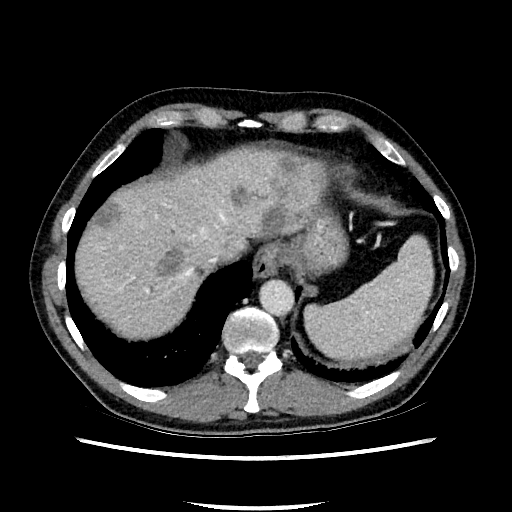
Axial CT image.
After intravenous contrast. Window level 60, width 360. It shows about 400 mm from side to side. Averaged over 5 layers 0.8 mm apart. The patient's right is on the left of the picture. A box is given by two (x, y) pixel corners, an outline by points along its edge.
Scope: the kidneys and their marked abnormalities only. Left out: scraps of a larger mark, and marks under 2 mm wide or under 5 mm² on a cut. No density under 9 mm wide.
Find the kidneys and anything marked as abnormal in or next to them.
The slice lies above the level of the kidneys, by about 5 cm; no kidney tissue is cut.